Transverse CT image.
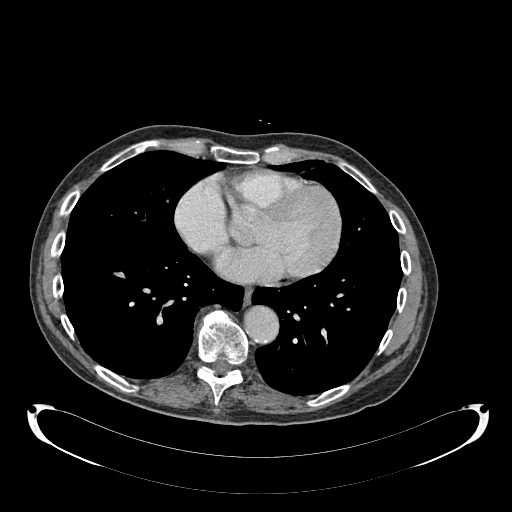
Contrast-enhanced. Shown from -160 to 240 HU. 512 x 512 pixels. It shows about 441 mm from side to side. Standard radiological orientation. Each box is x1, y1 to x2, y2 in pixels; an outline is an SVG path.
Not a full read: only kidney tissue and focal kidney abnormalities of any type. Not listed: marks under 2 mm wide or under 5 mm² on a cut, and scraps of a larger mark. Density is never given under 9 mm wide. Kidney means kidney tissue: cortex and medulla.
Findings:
This slice is about 7 cm above the level of the kidneys and shows no kidney.